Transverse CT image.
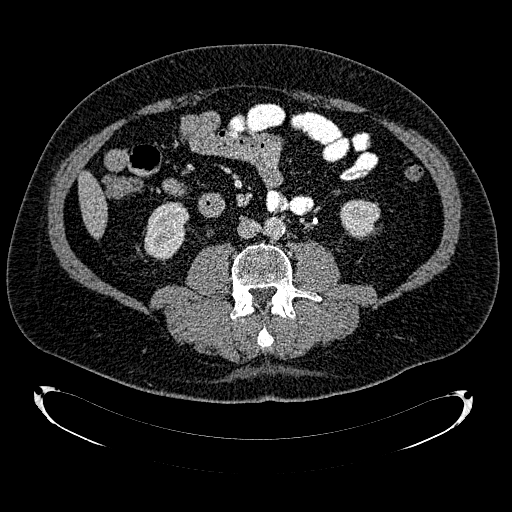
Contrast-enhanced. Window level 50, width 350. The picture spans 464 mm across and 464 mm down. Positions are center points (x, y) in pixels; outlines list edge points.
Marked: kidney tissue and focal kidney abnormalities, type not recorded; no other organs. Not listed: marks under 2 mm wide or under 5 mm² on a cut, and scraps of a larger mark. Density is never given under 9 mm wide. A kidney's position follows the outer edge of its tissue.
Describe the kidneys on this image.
Right kidney tissue: outline (170, 202) (179, 203) (187, 211) (189, 215) (189, 221) (183, 227) (185, 236) (178, 251) (168, 259) (156, 259) (146, 254) (143, 247) (148, 231) (148, 222) (154, 210) (160, 205), cut through its lower pole. Left kidney tissue: outline (350, 201) (371, 202) (378, 206) (380, 215) (371, 232) (363, 236) (352, 236) (347, 233) (342, 225) (341, 212) (344, 205).
No focal abnormality is marked in either kidney on this image.